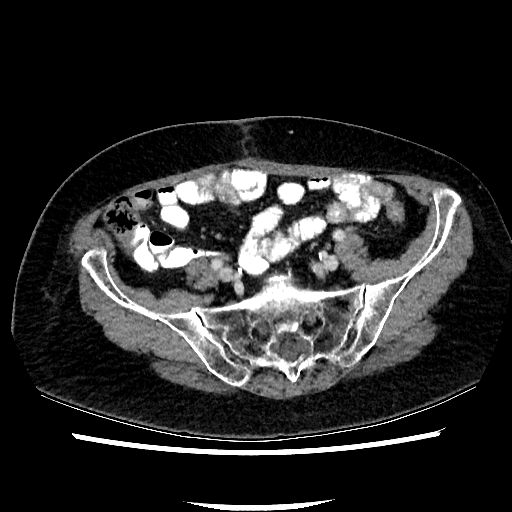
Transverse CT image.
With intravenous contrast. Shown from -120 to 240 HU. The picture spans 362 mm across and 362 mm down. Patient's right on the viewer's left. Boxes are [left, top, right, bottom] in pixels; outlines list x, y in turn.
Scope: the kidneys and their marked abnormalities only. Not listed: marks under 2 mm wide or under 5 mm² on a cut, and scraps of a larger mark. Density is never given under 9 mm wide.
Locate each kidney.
No kidney is on this slice, which lies about 6 cm below the level of the kidneys.
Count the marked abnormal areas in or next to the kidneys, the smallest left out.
None.